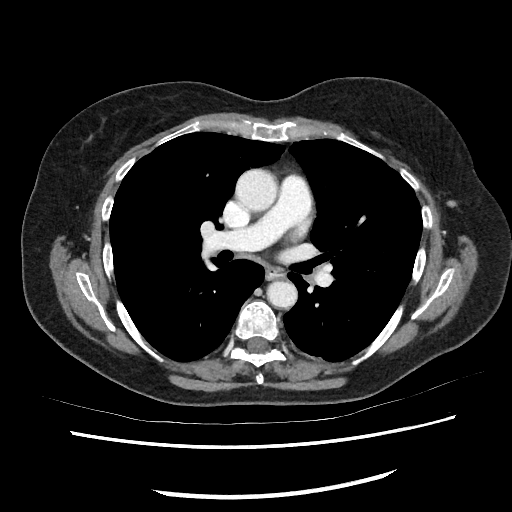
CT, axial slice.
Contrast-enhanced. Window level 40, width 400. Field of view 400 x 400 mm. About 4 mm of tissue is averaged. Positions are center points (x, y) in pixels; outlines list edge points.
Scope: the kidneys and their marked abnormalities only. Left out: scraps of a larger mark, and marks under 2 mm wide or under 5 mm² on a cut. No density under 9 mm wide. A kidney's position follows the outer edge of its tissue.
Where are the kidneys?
No kidney is on this slice, which lies roughly 12 cm above the level of the kidneys.
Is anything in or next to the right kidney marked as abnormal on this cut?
No.
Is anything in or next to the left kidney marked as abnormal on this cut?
No.